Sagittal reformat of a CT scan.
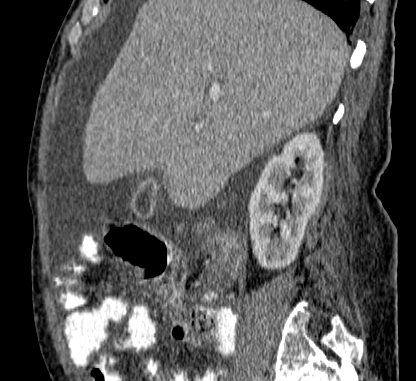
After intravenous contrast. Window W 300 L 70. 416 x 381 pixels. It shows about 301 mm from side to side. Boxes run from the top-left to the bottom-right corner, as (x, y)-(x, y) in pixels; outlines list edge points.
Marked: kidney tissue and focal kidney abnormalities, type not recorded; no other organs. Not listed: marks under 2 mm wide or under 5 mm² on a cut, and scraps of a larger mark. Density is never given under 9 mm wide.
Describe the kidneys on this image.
The right renal parenchyma is at (248, 128)-(326, 273).
The right kidney shows no marked abnormality here.